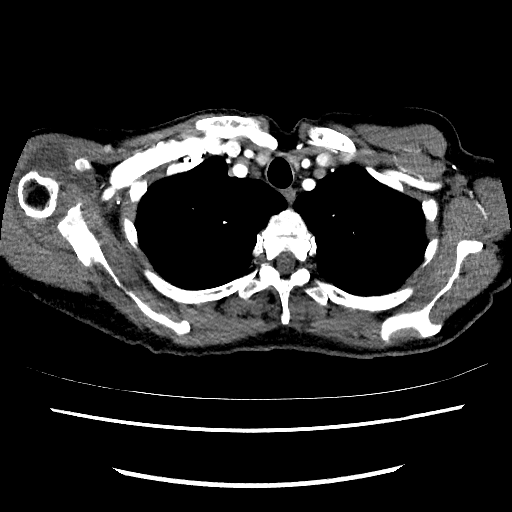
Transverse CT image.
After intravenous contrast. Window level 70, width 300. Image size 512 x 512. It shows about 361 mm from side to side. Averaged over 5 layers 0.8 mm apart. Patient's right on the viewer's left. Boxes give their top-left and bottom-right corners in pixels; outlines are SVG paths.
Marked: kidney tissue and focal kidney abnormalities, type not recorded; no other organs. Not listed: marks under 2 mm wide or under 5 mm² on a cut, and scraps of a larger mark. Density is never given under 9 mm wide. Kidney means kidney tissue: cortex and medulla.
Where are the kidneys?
No kidney is on this slice, which lies about 20 cm above the level of the kidneys.
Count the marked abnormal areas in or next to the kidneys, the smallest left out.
None.